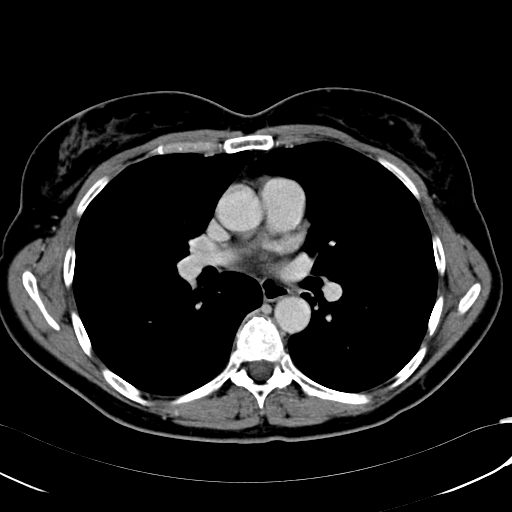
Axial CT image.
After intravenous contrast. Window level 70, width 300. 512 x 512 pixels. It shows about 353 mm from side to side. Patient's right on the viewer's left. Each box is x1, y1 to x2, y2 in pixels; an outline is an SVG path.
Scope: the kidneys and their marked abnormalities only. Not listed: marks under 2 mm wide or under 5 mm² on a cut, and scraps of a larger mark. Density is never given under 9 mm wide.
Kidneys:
This slice is about 14 cm above the level of the kidneys and shows no kidney.